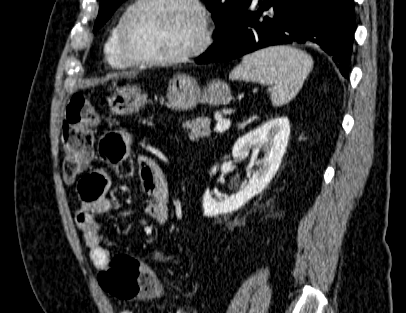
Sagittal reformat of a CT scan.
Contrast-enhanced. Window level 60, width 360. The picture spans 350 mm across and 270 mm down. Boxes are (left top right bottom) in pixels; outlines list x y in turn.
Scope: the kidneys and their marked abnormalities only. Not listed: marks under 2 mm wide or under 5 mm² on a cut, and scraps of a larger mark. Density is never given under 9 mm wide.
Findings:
Left kidney tissue: outline (280 115 287 117 290 131 288 143 284 151 280 167 272 181 268 184 266 188 257 195 254 195 239 209 236 209 232 212 219 214 217 216 207 216 203 209 204 194 206 192 210 192 216 198 223 199 237 192 251 177 253 165 264 155 264 153 261 150 250 150 248 152 249 153 245 158 235 158 232 155 232 150 235 143 247 132 250 132 252 129 255 129 270 118 278 117).
The left kidney shows no marked focal lesion here.